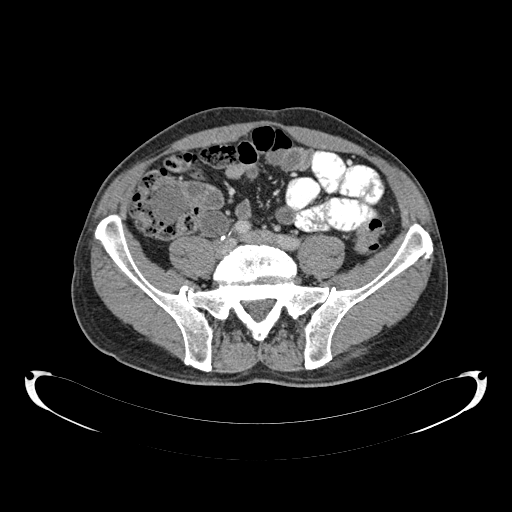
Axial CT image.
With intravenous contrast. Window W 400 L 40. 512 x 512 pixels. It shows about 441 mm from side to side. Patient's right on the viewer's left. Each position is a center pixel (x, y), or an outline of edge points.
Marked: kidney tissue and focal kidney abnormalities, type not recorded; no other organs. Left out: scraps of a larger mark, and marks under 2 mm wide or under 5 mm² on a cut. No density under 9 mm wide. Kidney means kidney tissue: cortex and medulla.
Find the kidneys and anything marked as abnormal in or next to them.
No kidney is on this slice, which lies about 5 cm below the level of the kidneys.